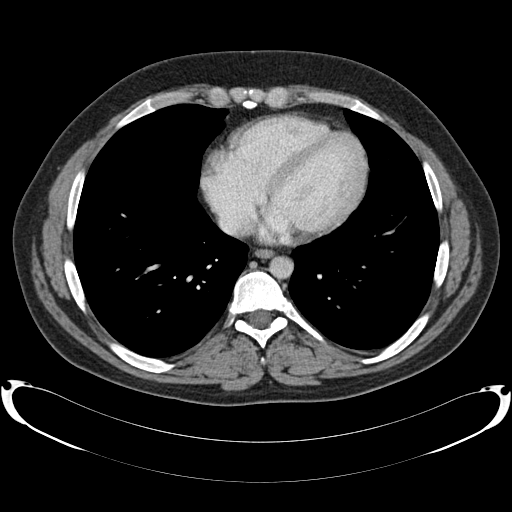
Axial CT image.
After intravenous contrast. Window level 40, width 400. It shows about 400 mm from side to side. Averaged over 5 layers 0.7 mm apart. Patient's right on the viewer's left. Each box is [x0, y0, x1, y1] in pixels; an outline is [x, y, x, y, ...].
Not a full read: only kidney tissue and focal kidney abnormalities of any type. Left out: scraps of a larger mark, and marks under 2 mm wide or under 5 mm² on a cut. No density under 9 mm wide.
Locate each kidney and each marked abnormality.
No kidney is on this slice, which lies about 10 cm above the level of the kidneys.